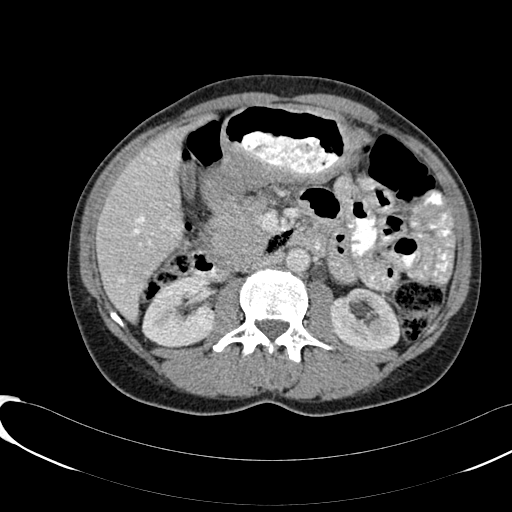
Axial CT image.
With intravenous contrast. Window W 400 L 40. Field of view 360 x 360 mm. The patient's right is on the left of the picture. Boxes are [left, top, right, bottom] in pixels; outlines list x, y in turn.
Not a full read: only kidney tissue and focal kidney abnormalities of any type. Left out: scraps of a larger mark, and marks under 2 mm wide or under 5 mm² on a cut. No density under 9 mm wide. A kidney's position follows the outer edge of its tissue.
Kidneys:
The right renal parenchyma is at [140, 274, 216, 348]. The left renal parenchyma is at [329, 287, 402, 353].
No focal abnormality is marked in either kidney on this image.